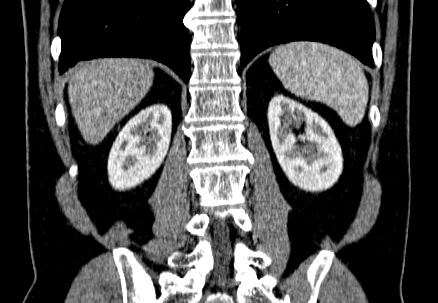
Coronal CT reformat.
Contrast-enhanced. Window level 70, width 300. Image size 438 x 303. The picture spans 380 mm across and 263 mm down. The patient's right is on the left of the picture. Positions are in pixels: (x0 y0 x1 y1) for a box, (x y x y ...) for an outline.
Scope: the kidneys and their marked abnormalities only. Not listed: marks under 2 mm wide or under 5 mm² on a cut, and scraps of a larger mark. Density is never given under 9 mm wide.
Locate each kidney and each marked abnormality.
Right kidney tissue: outline (154 104 164 104 170 109 172 113 171 140 165 157 159 168 143 183 136 187 132 187 130 190 117 190 108 179 107 173 108 157 112 145 119 131 131 118 143 109 146 109). Left kidney tissue: outline (275 95 289 97 297 102 300 102 329 123 331 129 339 142 343 154 342 173 338 181 331 188 325 190 302 190 288 180 276 157 271 144 268 109 269 102).
No focal abnormality is marked in either kidney on this image.